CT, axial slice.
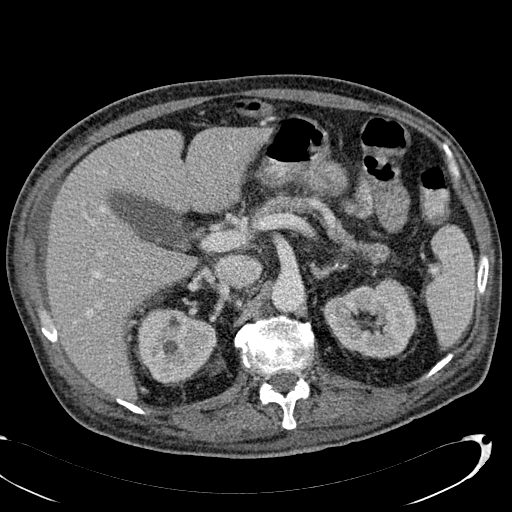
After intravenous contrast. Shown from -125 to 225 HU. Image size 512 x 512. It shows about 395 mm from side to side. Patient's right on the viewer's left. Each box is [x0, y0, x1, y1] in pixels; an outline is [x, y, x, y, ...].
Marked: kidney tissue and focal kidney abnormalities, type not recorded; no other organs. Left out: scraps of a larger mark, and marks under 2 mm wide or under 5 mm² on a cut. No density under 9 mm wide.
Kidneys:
The right renal parenchyma is at [137, 307, 218, 386]. Left kidney [322, 278, 418, 360], cut through its upper third.
10 x 9 mm abnormality of the right kidney, anterior part, at [167, 315, 182, 327].
The left kidney shows no marked abnormality here.